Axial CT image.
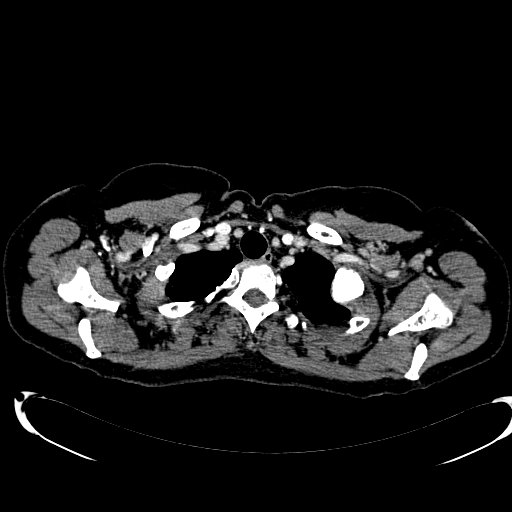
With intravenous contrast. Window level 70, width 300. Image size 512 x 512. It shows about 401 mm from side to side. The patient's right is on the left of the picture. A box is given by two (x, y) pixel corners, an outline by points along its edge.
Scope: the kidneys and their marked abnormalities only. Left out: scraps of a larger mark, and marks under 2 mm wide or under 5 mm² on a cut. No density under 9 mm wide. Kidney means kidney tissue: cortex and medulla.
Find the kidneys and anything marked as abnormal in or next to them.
This slice is roughly 26 cm above the level of the kidneys and shows no kidney.